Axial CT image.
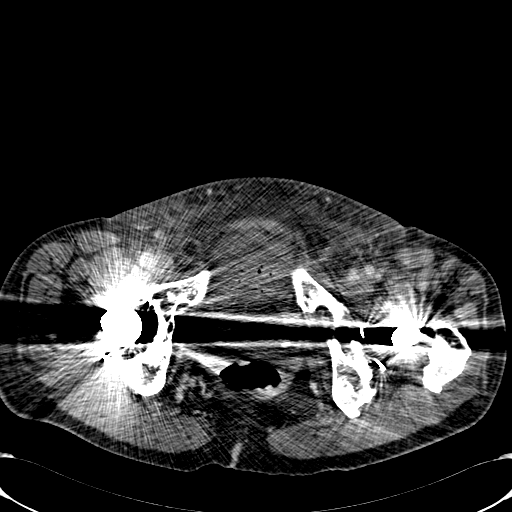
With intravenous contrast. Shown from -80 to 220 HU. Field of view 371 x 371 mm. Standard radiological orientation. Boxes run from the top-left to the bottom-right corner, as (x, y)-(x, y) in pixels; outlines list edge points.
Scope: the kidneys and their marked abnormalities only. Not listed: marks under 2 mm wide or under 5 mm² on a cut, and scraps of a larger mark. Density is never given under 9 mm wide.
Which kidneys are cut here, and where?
The slice lies below the level of the kidneys, by roughly 17 cm; no kidney tissue is cut.
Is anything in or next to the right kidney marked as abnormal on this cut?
No.
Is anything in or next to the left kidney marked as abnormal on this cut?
No.